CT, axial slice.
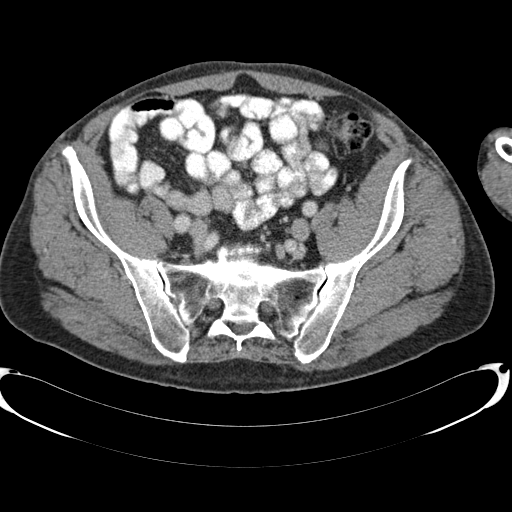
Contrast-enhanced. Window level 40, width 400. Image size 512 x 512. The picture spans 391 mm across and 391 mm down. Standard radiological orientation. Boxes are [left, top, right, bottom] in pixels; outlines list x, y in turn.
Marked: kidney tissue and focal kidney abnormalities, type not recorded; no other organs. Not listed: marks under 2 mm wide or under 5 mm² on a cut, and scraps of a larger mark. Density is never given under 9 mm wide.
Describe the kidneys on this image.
No kidney is on this slice, which lies about 9 cm below the level of the kidneys.